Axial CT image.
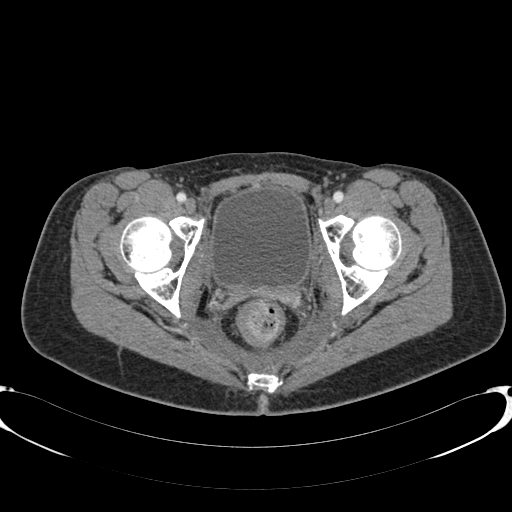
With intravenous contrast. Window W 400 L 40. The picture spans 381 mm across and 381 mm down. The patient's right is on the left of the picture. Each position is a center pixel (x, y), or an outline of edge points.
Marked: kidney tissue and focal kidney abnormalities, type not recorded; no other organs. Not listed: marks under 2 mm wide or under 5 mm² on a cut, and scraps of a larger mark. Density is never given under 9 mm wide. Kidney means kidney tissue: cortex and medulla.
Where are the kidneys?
No kidney is on this slice, which lies roughly 15 cm below the level of the kidneys.
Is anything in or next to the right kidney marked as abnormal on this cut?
No.
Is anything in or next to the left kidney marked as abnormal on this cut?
No.